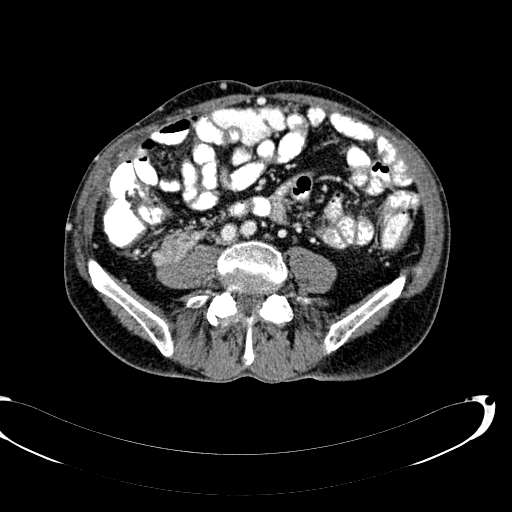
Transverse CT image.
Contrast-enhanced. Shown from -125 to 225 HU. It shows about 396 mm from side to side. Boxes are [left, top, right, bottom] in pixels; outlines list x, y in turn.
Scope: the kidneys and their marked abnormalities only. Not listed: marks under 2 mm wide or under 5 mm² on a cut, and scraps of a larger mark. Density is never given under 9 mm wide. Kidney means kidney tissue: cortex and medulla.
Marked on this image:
The slice lies below the level of the kidney, by less than 3 cm; no kidney tissue is cut.